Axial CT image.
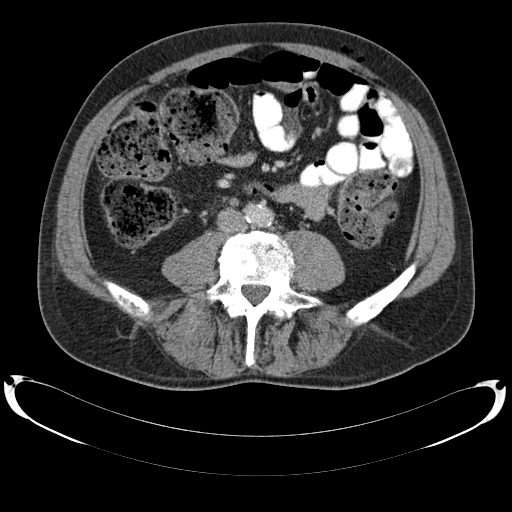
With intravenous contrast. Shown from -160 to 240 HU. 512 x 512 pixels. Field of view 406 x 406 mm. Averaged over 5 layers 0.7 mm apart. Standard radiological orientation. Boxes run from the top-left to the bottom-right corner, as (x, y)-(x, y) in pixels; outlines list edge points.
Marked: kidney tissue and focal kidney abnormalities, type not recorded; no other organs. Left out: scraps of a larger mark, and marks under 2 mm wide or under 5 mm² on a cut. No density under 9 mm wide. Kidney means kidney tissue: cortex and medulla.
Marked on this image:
The slice lies below the level of the kidneys, by less than 3 cm; no kidney tissue is cut.